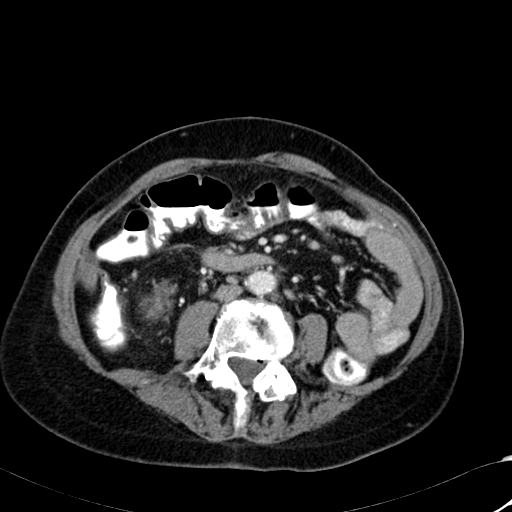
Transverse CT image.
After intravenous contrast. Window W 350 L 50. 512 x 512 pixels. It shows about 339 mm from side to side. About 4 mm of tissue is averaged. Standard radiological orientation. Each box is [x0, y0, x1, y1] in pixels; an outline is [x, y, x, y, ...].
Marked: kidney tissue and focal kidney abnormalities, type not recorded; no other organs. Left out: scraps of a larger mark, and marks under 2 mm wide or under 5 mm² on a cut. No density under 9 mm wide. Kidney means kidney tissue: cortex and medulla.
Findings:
Right kidney tissue: [147, 286, 172, 316]; the slice crosses its lower third. No left kidney on this image.
The right kidney shows no marked abnormality here.